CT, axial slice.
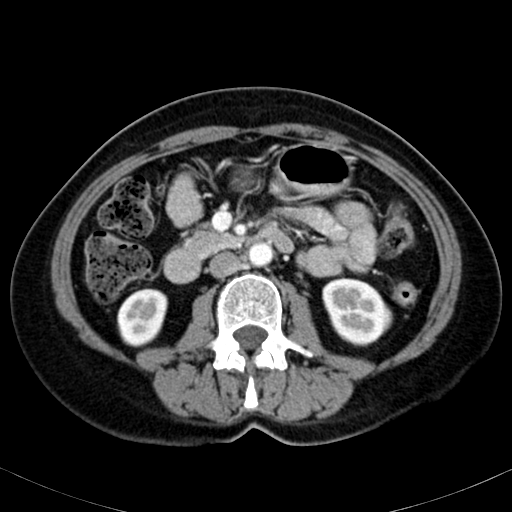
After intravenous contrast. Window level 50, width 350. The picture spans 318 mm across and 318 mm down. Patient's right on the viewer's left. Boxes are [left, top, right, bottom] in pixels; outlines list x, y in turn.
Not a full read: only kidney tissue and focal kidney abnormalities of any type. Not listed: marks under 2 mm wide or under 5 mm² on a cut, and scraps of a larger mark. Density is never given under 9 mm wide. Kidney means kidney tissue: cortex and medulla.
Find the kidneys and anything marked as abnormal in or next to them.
Right kidney tissue: [116, 288, 169, 347], cut through its lower pole. The left renal parenchyma is at [320, 277, 393, 346], cut through its lower pole.
No focal abnormality is recorded in either kidney on this cut.